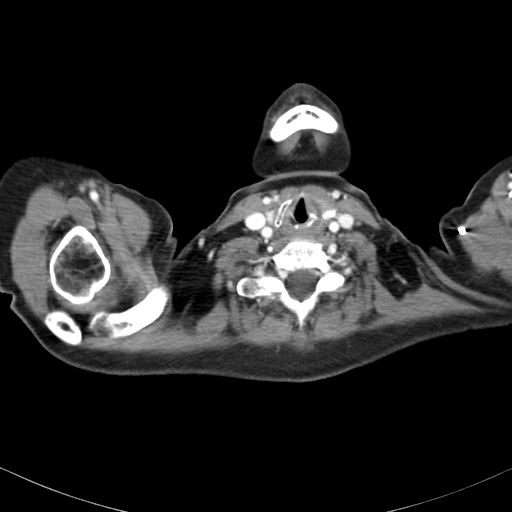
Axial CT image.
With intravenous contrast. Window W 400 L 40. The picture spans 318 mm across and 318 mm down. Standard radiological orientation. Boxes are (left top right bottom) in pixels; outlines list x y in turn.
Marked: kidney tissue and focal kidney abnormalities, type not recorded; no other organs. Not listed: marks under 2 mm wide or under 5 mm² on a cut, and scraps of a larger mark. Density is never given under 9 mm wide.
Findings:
The slice lies above the level of the kidneys, by roughly 26 cm; no kidney tissue is cut.